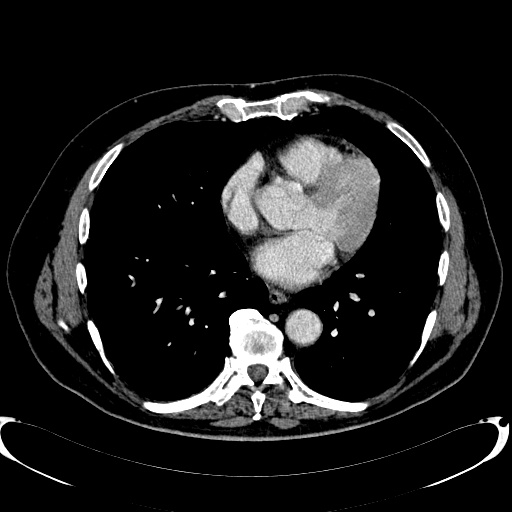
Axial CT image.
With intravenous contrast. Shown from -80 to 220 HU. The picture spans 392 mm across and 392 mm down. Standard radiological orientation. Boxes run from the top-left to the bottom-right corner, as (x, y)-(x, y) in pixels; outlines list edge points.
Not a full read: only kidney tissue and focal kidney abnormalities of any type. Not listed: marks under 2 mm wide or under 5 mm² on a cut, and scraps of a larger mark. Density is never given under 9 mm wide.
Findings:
The slice lies above the level of the kidneys, by roughly 10 cm; no kidney tissue is cut.